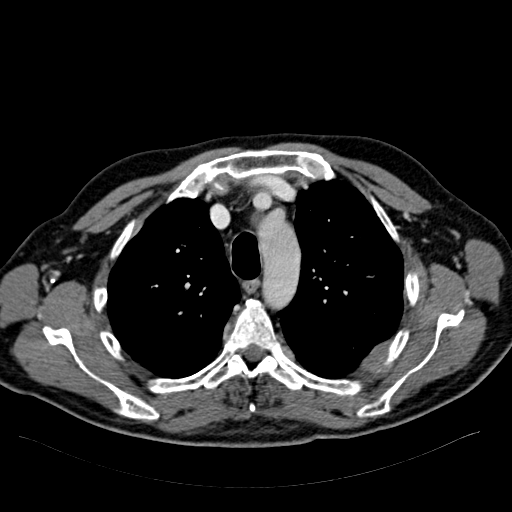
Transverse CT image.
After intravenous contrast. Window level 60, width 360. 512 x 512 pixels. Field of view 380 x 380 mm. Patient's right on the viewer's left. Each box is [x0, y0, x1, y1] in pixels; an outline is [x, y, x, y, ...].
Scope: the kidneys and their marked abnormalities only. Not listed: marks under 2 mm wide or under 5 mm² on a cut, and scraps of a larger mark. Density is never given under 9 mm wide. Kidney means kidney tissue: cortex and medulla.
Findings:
This slice is roughly 21 cm above the level of the kidneys and shows no kidney.